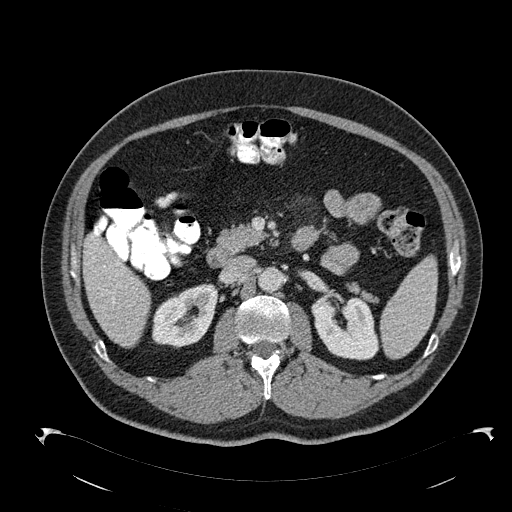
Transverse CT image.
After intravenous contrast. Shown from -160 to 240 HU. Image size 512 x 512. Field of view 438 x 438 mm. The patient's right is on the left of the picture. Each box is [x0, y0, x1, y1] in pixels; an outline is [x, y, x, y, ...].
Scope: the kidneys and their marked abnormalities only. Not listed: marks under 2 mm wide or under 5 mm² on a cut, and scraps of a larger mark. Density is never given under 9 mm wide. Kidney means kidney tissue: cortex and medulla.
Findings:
Right kidney tissue: [151, 283, 219, 349]. Left kidney [311, 297, 380, 362]; the slice crosses its middle third.
No focal abnormality is marked in either kidney on this image.